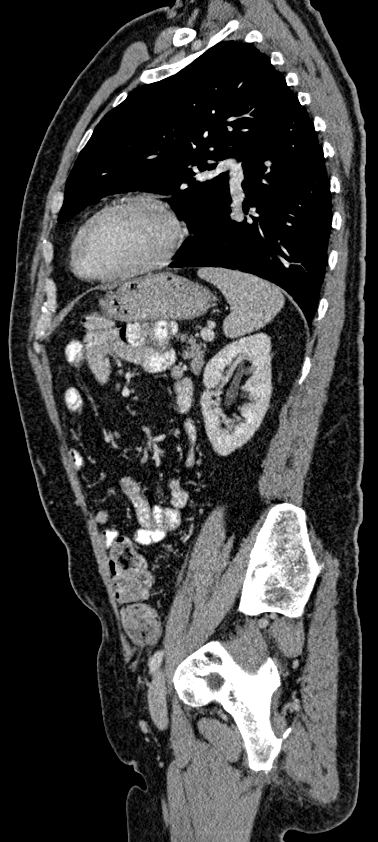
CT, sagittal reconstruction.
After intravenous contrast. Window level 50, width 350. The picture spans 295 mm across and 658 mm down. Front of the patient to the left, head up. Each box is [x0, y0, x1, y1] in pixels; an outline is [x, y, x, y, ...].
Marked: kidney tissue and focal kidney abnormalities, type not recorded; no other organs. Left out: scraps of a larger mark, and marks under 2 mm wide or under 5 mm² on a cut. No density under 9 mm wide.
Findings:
Left kidney [198, 332, 273, 458].
No focal abnormality is marked in the left kidney on this image.